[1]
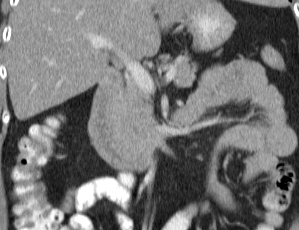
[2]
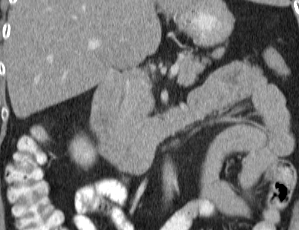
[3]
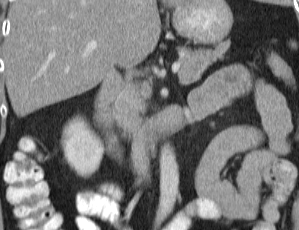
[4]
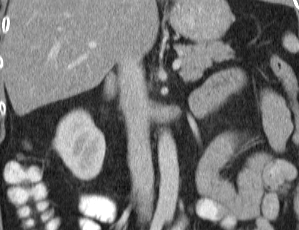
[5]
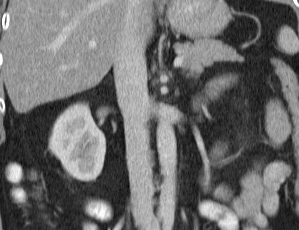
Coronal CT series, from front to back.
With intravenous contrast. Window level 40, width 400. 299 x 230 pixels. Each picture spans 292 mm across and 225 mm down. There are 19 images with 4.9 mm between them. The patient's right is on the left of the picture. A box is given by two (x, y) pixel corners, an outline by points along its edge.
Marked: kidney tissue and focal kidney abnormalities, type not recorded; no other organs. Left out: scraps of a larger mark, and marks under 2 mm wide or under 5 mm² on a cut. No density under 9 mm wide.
The right kidney comes into view on image 2. On image 2, right kidney (70, 138)-(96, 166). Images 1 to 5: no focal lesion recorded.
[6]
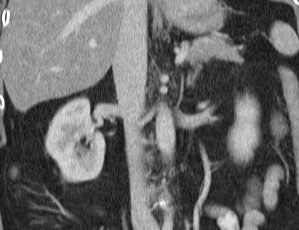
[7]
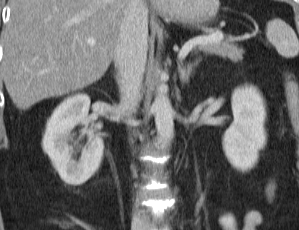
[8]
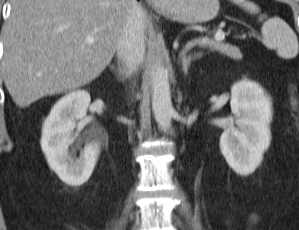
Left kidney: first seen on image 6. Image 7: right kidney (42, 92)-(105, 187) and left kidney (221, 86)-(267, 171). No focal lesion is marked on images 6 to 8.
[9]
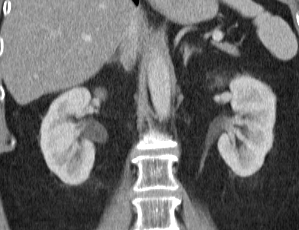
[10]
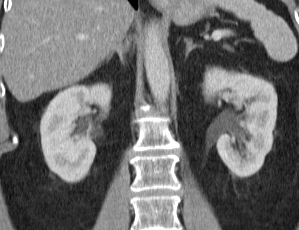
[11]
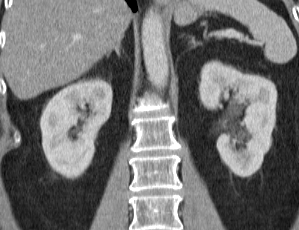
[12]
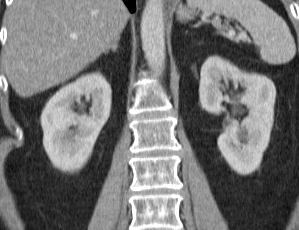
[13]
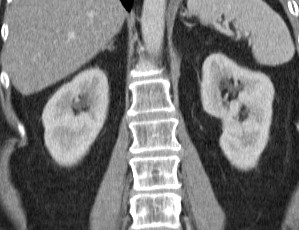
On image 13, right kidney (40, 67)-(110, 165) and left kidney (199, 52)-(276, 171). No focal lesion is marked on images 9 to 13.
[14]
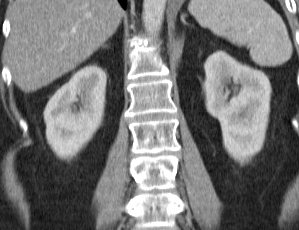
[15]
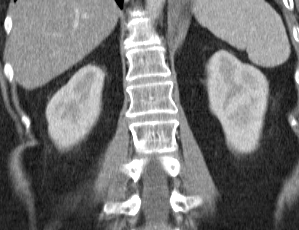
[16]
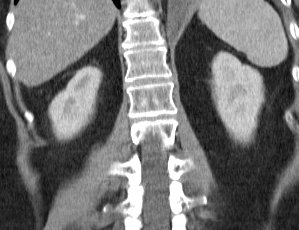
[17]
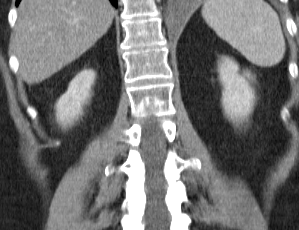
Image 15: right kidney (44, 63)-(106, 149) and left kidney (205, 49)-(270, 154). Images 14 to 17: no focal lesion recorded. The left kidney ends on image 17.
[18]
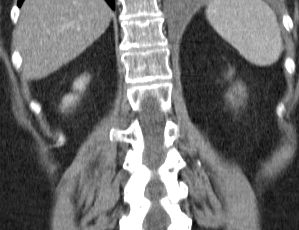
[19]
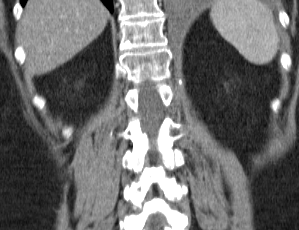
Images 18 to 19: no focal lesion recorded. The right kidney ends on image 18.
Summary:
The right kidney measures about 12.5 cm from pole to pole (tissue volume about 220 mL), with no marked focal lesions.
The left kidney measures about 13 cm from pole to pole (tissue volume about 200 mL), with no marked focal lesions.